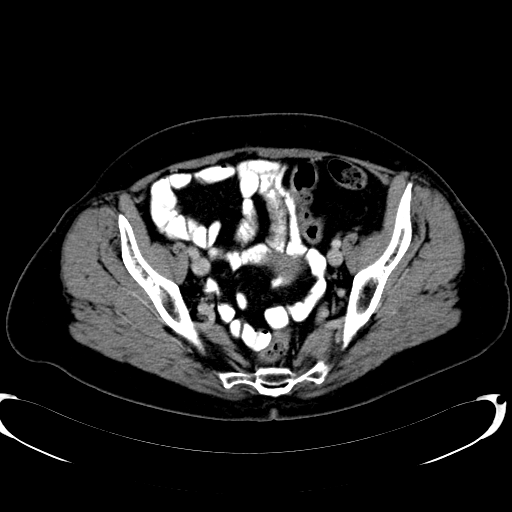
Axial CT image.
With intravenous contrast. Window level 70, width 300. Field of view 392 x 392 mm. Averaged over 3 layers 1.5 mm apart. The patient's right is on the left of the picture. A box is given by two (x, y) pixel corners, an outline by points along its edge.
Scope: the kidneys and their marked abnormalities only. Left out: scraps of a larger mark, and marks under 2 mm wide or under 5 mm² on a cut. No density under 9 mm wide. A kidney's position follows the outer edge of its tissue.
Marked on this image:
No kidney is on this slice, which lies roughly 10 cm below the level of the kidneys.